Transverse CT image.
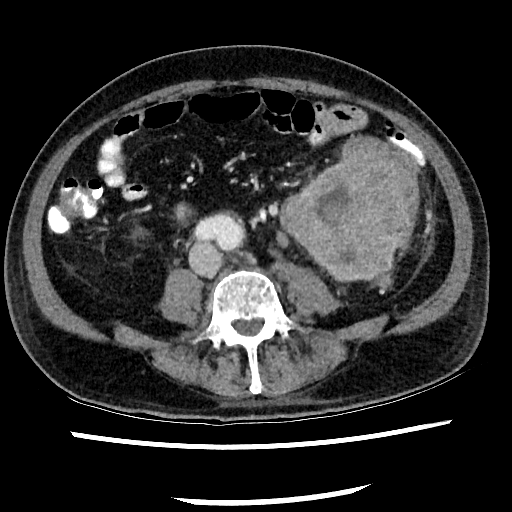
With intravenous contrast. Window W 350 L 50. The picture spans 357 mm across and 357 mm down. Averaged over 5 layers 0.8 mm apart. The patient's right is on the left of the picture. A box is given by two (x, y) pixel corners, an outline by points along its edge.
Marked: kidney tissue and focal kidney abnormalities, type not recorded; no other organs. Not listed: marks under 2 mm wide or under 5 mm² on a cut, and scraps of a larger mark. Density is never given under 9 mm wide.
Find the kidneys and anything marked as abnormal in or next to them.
Right kidney tissue: (130, 225)-(148, 242). On the left, this cut meets only the lesion; it joins the kidney tissue on other slices.
107 mm lesion of the left kidney, outline (359, 136) (376, 138) (385, 143) (392, 144) (399, 149) (409, 153) (416, 162) (415, 177) (417, 187) (417, 211) (414, 218) (413, 230) (409, 241) (404, 246) (396, 250) (391, 257) (389, 267) (386, 272) (386, 273) (392, 279) (390, 286) (388, 287) (382, 287) (370, 279) (362, 281) (348, 281) (338, 278) (312, 256) (300, 243) (296, 236) (283, 226) (279, 218) (279, 208) (281, 204) (288, 198) (299, 196) (317, 175) (337, 163) (342, 158) (348, 142) (351, 139); attenuation near 70 HU.
No lesion is recorded in the right kidney on this cut.